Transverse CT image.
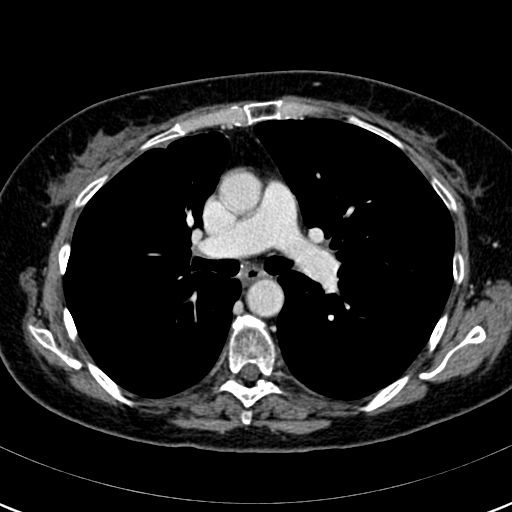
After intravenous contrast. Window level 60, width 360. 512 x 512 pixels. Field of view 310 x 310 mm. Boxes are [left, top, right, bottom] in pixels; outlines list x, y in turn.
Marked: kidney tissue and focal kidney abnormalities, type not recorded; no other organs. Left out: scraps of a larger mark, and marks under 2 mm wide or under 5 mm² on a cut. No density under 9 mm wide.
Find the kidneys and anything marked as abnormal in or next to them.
No kidney is on this slice, which lies about 14 cm above the level of the kidneys.